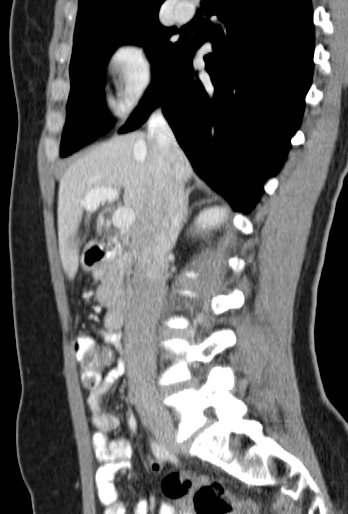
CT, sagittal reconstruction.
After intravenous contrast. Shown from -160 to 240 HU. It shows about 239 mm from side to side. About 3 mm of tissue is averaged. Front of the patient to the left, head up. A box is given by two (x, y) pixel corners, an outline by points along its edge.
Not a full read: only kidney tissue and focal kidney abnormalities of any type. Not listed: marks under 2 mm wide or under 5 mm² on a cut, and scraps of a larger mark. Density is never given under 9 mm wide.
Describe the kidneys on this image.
Right kidney (193, 204)-(230, 234).
No abnormality is recorded in the right kidney on this cut.